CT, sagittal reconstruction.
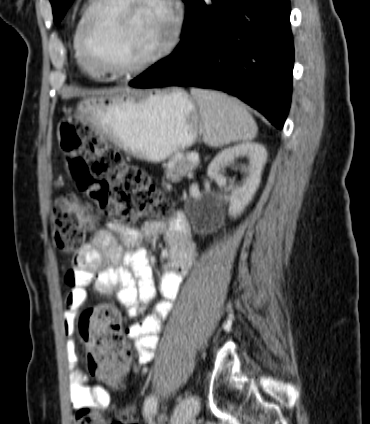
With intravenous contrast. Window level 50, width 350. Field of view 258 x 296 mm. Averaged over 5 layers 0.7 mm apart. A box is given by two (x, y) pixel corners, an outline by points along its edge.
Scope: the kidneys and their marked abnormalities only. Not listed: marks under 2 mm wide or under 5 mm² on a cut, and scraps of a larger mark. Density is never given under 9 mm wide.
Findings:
Left kidney tissue: outline (243, 142) (258, 142) (265, 147) (267, 158) (262, 170) (259, 185) (253, 195) (251, 202) (240, 215) (233, 217) (229, 212) (229, 192) (227, 191) (235, 185) (238, 185) (241, 182) (245, 176) (245, 169) (248, 161) (245, 158) (238, 158) (235, 164) (228, 166) (221, 171) (221, 173) (227, 177) (228, 183) (226, 186) (218, 185) (214, 180) (208, 176) (207, 170) (212, 160) (220, 151).
No focal abnormality is recorded in the left kidney on this cut.